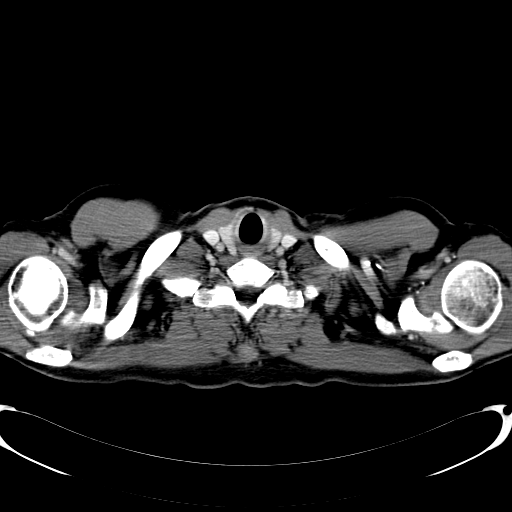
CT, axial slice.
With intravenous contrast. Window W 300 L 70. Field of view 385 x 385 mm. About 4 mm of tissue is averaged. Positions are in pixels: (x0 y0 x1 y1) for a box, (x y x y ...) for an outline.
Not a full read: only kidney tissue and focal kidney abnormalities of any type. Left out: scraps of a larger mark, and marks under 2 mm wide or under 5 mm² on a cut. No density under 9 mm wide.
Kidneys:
No kidney is on this slice, which lies roughly 32 cm above the level of the kidneys.